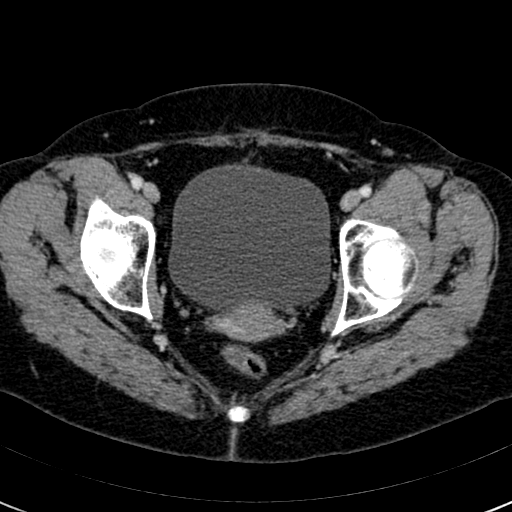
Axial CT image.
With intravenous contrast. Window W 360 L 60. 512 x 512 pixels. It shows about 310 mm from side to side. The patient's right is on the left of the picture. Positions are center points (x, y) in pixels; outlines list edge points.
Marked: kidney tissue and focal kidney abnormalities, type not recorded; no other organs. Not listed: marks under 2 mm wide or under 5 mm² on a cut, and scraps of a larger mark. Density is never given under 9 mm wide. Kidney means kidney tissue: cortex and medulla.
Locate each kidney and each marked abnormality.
The slice lies below the level of the kidneys, by roughly 18 cm; no kidney tissue is cut.